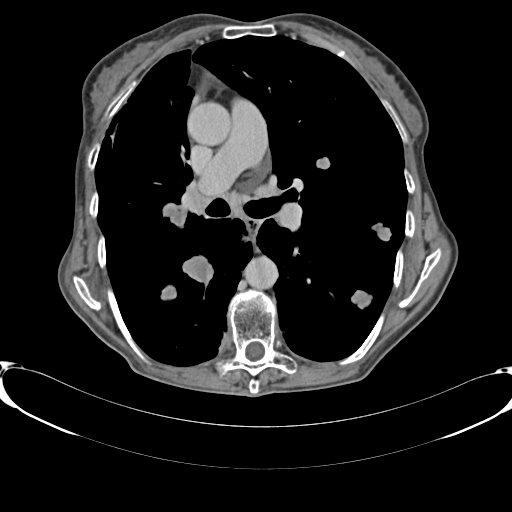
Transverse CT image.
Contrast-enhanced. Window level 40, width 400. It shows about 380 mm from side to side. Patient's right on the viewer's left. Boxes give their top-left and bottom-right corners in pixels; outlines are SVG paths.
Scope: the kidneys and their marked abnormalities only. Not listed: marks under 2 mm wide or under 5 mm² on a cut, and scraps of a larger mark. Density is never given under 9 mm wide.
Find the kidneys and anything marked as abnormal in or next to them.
This slice is about 10 cm above the level of the kidneys and shows no kidney.